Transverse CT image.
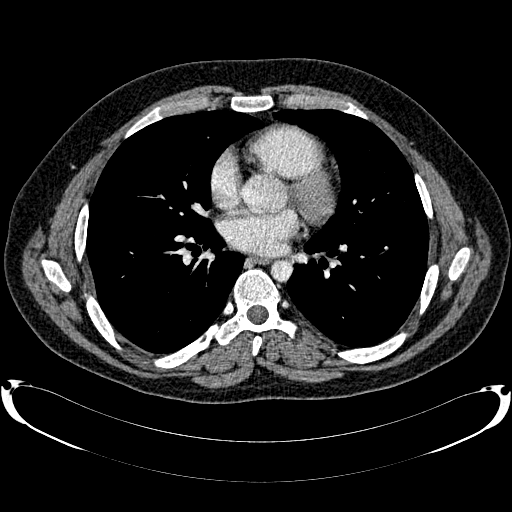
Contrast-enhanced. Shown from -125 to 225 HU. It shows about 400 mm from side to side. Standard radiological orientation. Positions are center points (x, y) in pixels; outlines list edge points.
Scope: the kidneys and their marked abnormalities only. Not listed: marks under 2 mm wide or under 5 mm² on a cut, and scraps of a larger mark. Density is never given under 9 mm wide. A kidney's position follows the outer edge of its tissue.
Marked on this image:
No kidney is on this slice, which lies roughly 14 cm above the level of the kidneys.